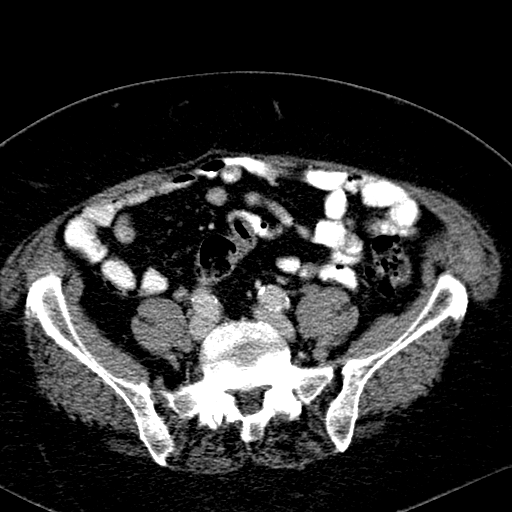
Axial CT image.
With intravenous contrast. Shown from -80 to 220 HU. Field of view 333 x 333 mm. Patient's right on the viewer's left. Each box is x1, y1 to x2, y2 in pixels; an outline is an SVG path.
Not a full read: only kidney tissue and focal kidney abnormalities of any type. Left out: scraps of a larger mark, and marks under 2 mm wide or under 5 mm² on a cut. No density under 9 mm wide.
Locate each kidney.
No kidney is on this slice, which lies roughly 5 cm below the level of the kidneys.
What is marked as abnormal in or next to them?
None.